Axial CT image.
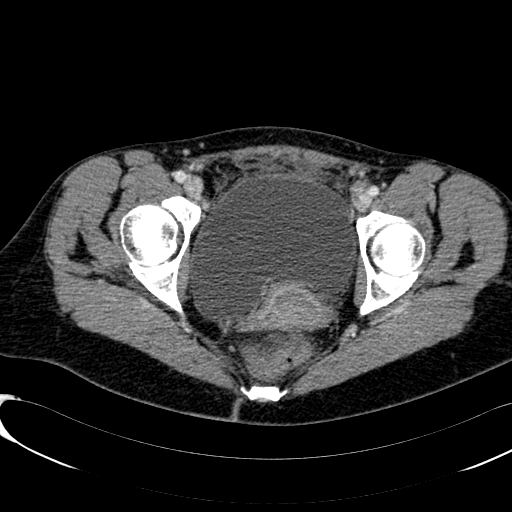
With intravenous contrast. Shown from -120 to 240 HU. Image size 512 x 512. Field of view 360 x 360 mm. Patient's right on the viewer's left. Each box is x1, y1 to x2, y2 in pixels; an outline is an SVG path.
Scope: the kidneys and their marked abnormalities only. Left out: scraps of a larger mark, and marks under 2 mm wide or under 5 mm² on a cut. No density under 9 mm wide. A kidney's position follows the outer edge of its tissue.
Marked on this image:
No kidney is on this slice, which lies roughly 15 cm below the level of the kidneys.